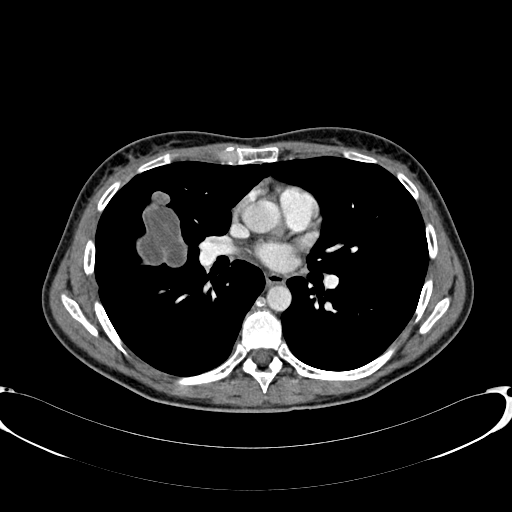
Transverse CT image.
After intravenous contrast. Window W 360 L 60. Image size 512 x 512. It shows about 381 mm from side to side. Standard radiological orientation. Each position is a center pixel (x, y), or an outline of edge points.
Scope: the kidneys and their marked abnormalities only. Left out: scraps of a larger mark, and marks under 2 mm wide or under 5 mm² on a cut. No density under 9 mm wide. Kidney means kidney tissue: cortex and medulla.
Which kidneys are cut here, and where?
No kidney is on this slice, which lies about 12 cm above the level of the kidneys.
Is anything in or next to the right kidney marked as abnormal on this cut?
No.
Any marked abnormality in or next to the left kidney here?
No.